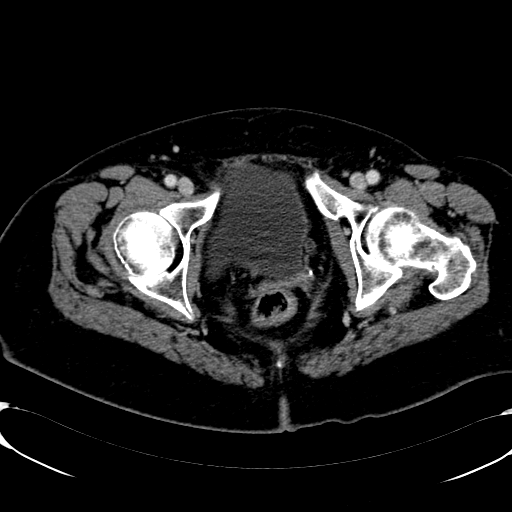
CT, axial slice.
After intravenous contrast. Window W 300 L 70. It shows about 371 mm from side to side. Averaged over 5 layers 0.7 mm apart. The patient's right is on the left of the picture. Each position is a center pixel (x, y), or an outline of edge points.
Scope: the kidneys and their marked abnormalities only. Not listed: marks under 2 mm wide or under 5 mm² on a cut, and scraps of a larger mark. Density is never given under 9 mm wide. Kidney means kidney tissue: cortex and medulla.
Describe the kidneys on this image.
No kidney is on this slice, which lies about 17 cm below the level of the kidneys.